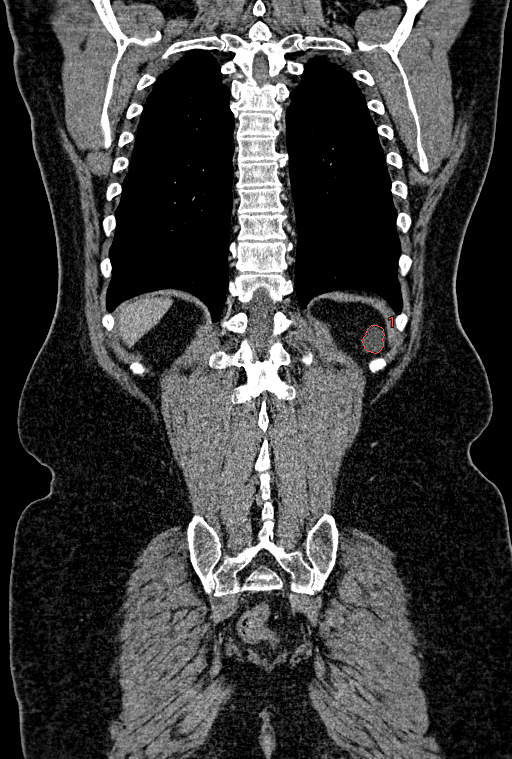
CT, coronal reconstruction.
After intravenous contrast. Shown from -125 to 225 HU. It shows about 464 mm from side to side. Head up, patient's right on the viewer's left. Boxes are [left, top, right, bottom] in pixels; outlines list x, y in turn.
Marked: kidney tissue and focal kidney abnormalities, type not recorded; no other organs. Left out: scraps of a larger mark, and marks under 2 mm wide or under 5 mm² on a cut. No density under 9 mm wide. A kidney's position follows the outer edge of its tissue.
No right kidney on this image. On the left, this cut meets only the focal lesion; it joins the kidney tissue on other slices.
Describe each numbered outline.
1. The left kidney has a focal lesion of 23 x 18 mm, average density 0 HU, near water density.